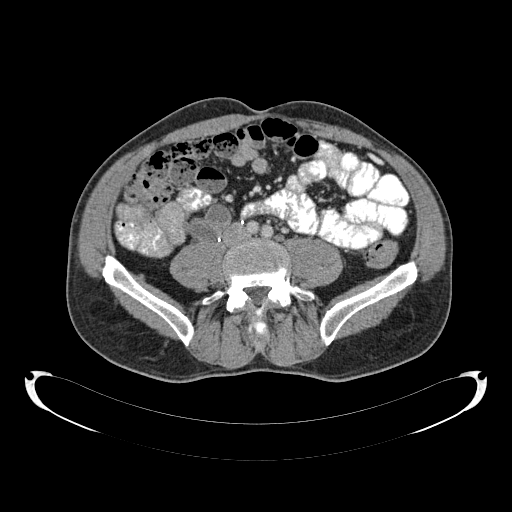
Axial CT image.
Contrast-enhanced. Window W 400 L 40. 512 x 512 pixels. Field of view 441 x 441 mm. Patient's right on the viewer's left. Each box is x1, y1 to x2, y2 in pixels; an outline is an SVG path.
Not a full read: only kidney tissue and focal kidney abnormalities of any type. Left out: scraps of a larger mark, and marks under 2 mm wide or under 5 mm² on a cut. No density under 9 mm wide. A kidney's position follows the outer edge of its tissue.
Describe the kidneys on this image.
No kidney is on this slice, which lies less than 3 cm below the level of the kidneys.